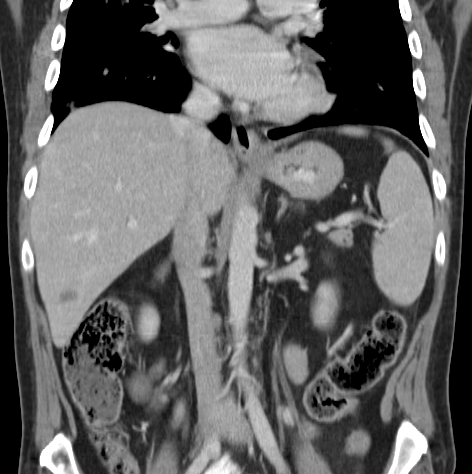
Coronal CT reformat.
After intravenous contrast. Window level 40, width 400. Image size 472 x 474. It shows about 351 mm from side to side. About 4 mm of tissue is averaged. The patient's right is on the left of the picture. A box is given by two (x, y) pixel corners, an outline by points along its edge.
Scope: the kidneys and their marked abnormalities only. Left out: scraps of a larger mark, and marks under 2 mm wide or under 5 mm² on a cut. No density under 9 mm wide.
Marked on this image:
Right kidney tissue: (137, 305)-(161, 342). Left kidney (311, 280)-(339, 329).
No focal abnormality is marked in either kidney on this image.